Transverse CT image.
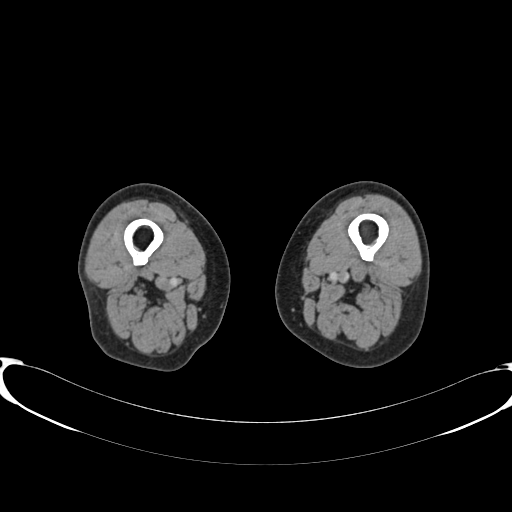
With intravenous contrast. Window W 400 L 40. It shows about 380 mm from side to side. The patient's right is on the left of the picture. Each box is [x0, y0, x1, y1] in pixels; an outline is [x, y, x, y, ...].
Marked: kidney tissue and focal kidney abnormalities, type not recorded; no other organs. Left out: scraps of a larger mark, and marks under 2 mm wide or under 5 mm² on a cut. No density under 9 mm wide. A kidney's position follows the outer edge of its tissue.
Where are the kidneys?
The slice lies below the level of the kidneys, by about 42 cm; no kidney tissue is cut.
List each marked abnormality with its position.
None.